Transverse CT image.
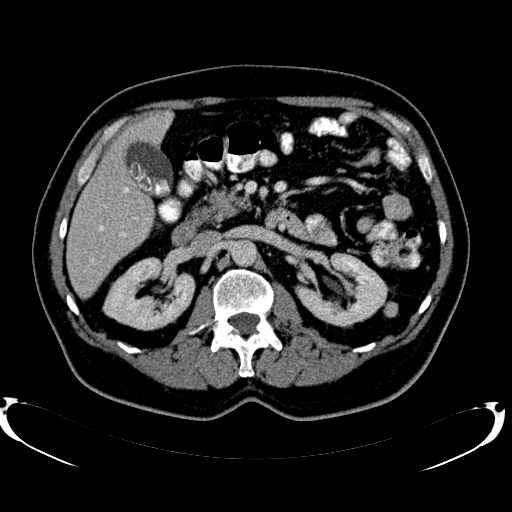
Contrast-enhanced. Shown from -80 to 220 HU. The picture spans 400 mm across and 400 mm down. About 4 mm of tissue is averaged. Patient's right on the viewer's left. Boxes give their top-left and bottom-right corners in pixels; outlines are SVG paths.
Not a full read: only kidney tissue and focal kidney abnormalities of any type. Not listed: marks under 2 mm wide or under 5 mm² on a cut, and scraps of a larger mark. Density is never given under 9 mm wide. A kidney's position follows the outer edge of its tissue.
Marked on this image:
Right kidney tissue: outline M150 258H156L159 262V271L157 277L149 278L136 288L133 293V295L136 299H152L159 306L164 304L168 300V296L175 290L176 278L181 274H189L194 278L195 290L187 308L173 321L156 329L140 330L131 327L108 315L105 311V301L112 286L125 271L135 264Z; the slice crosses its mid portion. Left kidney tissue: outline M336 253L350 255L351 257L364 262L382 278L385 286L388 289L387 298L380 310L374 316L362 322H358L356 324L339 326L326 323L319 319L303 305L296 289L299 286L313 290L326 301L332 302L334 305L338 306L343 310L352 305L356 301L357 297L356 284L352 277L333 267L330 257Z; the slice crosses its mid portion.
| Finding and side | Description | Size on this cut | Attenuation | Position |
|---|---|---|---|---|
| lesion, left kidney | lateral part | 1.3 x 1.1 cm | attenuation near 90 HU | x1=384 y1=300 x2=400 y2=319 |
No focal abnormality is marked in the right kidney on this image.